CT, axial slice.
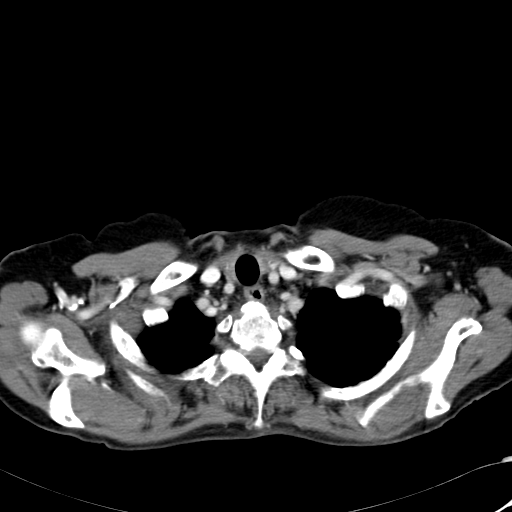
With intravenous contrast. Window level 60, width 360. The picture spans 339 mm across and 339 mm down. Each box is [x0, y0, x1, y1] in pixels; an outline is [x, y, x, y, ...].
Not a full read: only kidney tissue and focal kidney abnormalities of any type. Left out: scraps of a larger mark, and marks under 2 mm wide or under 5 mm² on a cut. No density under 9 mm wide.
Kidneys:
This slice is roughly 26 cm above the level of the kidney and shows no kidney.